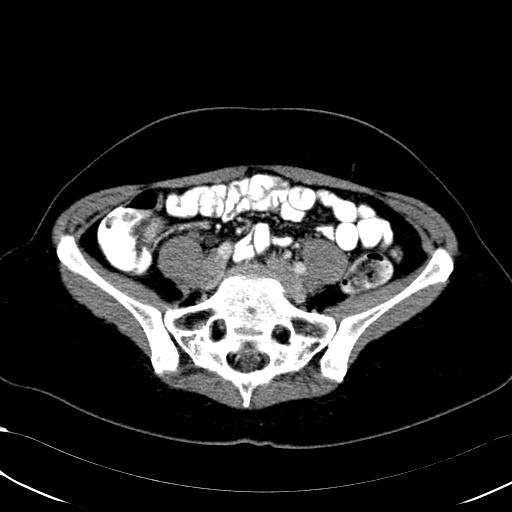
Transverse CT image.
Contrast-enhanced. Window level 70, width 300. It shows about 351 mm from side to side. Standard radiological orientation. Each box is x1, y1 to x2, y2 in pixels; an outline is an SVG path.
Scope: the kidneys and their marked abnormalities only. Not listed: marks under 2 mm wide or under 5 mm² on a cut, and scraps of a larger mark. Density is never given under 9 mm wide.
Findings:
No kidney is on this slice, which lies roughly 6 cm below the level of the kidneys.